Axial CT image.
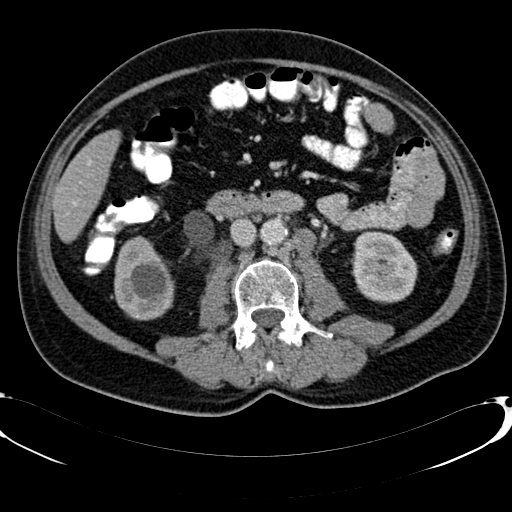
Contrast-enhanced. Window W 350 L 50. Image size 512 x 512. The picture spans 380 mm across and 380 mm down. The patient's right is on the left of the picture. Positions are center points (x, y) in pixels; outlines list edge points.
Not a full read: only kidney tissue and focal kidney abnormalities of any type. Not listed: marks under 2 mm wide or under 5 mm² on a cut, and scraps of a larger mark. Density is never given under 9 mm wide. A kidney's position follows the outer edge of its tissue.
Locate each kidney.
Right kidney tissue: outline (136, 237) (146, 239) (152, 245) (159, 259) (164, 264) (166, 269) (165, 273) (162, 273) (156, 267) (139, 267) (131, 277) (131, 282) (137, 292) (142, 296) (149, 298) (157, 296) (163, 291) (168, 281) (174, 285) (173, 302) (170, 307) (159, 317) (148, 319) (135, 318) (120, 308) (116, 300) (115, 275) (118, 257) (123, 246) (131, 239); the slice crosses its lower pole. Left kidney tissue: outline (369, 232) (391, 234) (403, 244) (403, 246) (407, 249) (412, 258) (415, 260) (416, 267) (418, 268) (418, 275) (416, 276) (414, 290) (406, 298) (402, 300) (397, 300) (396, 302) (379, 302) (378, 300) (368, 298) (367, 296) (362, 294) (360, 289) (358, 288) (356, 279) (354, 278) (353, 274) (353, 257) (354, 252) (356, 251) (356, 241) (361, 234), at the level of its lower pole.
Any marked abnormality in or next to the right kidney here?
No. No focal lesion is recorded in the right kidney on this cut.
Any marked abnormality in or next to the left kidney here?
No. The left kidney shows no marked focal lesion here.